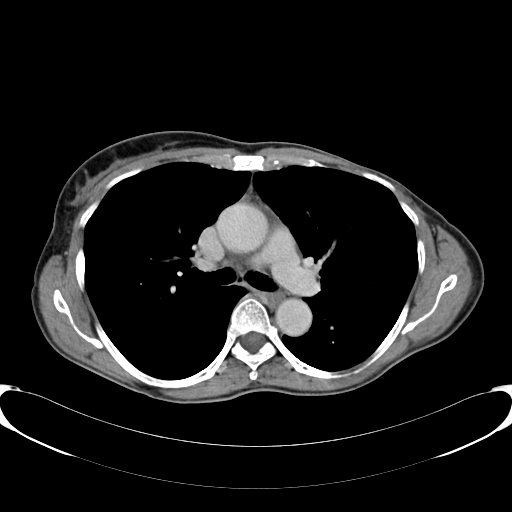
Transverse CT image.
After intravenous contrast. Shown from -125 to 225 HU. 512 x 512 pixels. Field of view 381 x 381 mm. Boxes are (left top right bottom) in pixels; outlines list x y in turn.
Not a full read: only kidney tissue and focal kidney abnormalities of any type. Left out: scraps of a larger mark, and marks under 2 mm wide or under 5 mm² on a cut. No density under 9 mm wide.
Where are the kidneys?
No kidney is on this slice, which lies roughly 14 cm above the level of the kidneys.
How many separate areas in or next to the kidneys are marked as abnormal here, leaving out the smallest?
None.